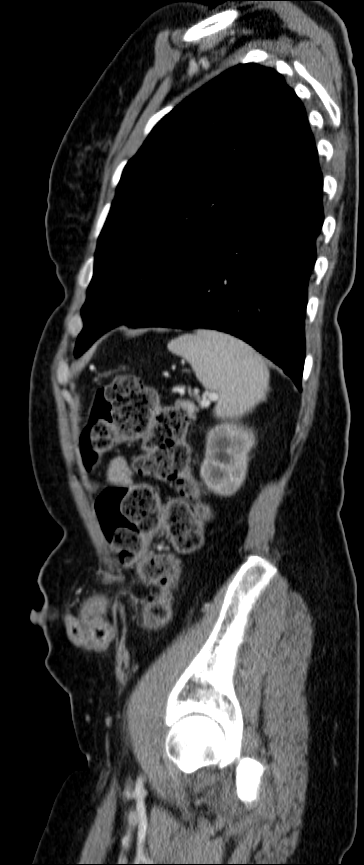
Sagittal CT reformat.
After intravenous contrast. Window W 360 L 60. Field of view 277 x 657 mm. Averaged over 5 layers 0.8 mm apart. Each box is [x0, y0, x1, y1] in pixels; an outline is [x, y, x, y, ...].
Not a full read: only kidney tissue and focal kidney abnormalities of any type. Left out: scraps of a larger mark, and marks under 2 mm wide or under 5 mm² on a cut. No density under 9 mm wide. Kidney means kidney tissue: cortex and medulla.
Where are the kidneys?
The left renal parenchyma is at [199, 421, 256, 498].
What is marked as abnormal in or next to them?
No focal abnormality is recorded in the left kidney on this cut.